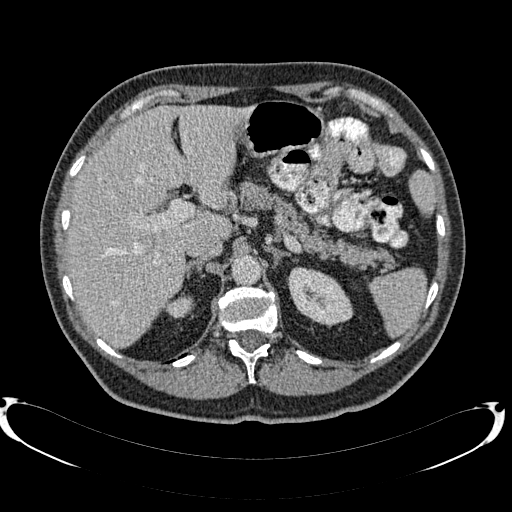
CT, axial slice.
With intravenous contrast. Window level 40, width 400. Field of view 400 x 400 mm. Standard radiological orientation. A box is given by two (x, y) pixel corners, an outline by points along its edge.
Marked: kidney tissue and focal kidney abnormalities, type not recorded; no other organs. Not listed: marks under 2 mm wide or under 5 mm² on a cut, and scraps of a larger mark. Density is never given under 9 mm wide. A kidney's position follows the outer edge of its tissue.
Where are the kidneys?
Right kidney tissue: outline (182, 298) (190, 301) (191, 310) (183, 316) (175, 317) (170, 315) (166, 311) (166, 308) (171, 305) (174, 301) (179, 300); the slice crosses its upper pole. Left kidney tissue: outline (298, 268) (320, 271) (321, 273) (337, 280) (339, 286) (342, 288) (342, 290) (348, 298) (349, 305) (352, 308) (352, 316) (348, 320) (343, 321) (342, 323) (336, 325) (324, 325) (322, 323) (319, 323) (318, 321) (312, 320) (309, 317) (303, 315) (298, 310) (296, 304) (294, 303) (291, 290) (289, 289) (289, 275) (291, 274) (291, 271) (293, 269); the slice crosses its upper pole.
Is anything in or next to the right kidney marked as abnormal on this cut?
No. The right kidney shows no marked focal lesion here.
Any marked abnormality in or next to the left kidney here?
No. The left kidney shows no marked focal lesion here.